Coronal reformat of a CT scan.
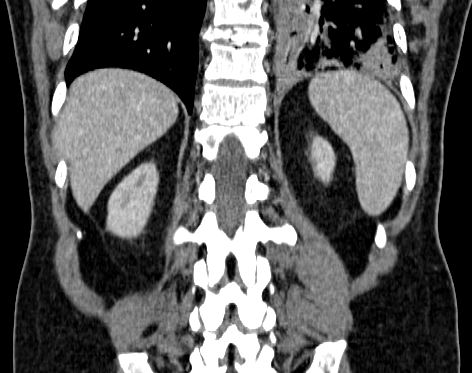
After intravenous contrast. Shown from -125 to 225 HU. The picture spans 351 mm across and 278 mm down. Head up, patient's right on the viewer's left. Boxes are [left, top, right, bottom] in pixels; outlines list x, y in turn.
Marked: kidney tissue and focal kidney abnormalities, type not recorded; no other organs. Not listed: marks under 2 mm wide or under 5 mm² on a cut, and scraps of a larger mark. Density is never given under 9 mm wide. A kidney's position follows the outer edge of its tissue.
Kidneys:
The right renal parenchyma is at [106, 159, 159, 240]. The left renal parenchyma is at [307, 133, 338, 185].
No focal abnormality is marked in either kidney on this image.